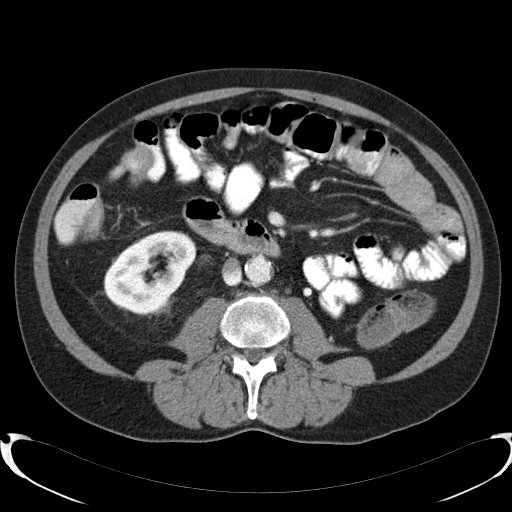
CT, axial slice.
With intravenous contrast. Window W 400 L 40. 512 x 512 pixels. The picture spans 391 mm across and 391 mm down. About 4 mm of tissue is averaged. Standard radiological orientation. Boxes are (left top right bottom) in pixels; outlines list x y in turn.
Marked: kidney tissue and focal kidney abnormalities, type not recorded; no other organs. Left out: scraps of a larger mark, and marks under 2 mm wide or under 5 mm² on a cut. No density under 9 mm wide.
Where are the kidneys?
Right kidney tissue: outline (162 232 185 234 187 237 190 238 195 246 196 255 194 261 187 268 185 278 183 279 182 283 169 297 165 308 157 313 152 313 144 316 143 314 132 312 131 310 124 309 121 306 115 304 109 299 106 293 104 281 107 271 117 260 119 255 128 247 136 244 137 242 143 240 144 238 151 236 152 234). The left kidney is absent.
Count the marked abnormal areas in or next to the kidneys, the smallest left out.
None to list on this cut.